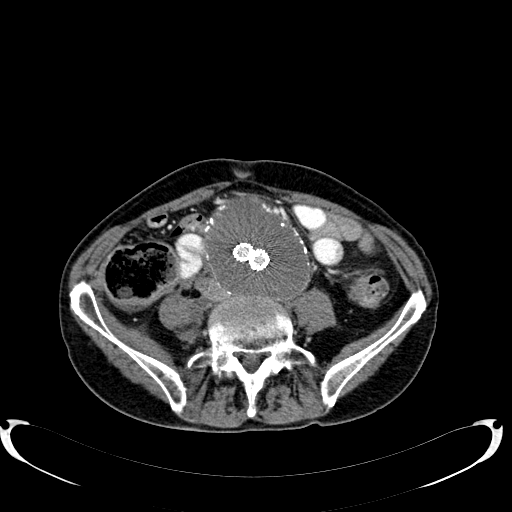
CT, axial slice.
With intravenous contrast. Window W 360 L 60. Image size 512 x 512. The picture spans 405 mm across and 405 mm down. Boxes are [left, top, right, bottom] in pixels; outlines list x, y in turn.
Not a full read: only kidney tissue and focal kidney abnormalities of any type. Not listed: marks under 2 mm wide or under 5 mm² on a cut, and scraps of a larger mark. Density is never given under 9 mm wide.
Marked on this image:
The slice lies below the level of the kidney, by less than 3 cm; no kidney tissue is cut.